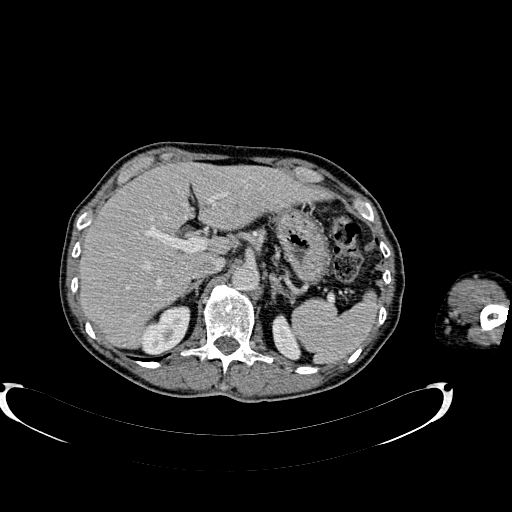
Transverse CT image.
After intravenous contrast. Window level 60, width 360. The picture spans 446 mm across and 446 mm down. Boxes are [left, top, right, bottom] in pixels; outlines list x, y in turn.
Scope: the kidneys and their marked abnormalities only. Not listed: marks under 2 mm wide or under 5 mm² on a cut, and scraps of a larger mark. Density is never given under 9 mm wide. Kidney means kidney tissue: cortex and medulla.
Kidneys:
Right kidney tissue: [139, 303, 192, 357]; the slice crosses its upper pole. Left kidney [271, 313, 302, 361], at the level of its upper pole.
No lesion is recorded in either kidney on this cut.